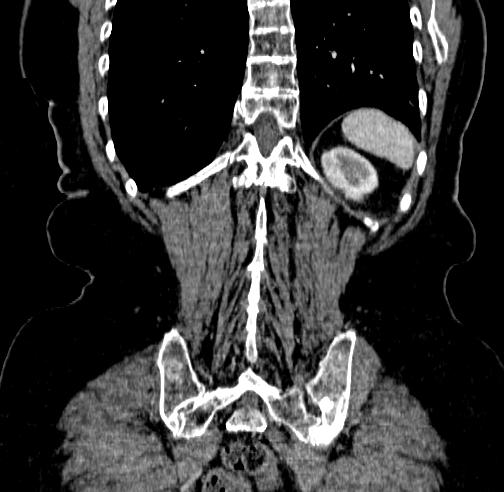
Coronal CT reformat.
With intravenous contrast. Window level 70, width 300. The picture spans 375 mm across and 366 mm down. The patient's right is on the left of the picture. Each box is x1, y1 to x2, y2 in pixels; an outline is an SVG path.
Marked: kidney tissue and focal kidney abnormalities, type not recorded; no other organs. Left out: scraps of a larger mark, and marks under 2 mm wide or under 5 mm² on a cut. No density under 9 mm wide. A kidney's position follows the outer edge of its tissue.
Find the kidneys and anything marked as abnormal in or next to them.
The right kidney is not seen on this cut. Left kidney tissue: outline M335 147H348L365 157L371 163L372 166L378 172V185L372 193L368 194L364 198H350L338 189L330 185L328 176L322 167L321 158L328 151H332Z.
The left kidney shows no marked abnormality here.